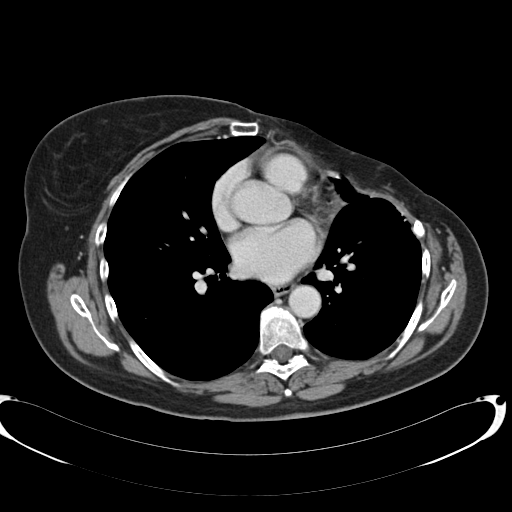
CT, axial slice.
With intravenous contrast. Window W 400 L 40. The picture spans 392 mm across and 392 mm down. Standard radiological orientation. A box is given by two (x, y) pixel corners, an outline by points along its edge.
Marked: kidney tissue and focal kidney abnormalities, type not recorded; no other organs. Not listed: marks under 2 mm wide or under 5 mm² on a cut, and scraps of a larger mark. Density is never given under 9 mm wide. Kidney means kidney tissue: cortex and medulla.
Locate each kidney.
This slice is about 12 cm above the level of the kidneys and shows no kidney.
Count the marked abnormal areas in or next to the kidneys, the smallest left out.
None.